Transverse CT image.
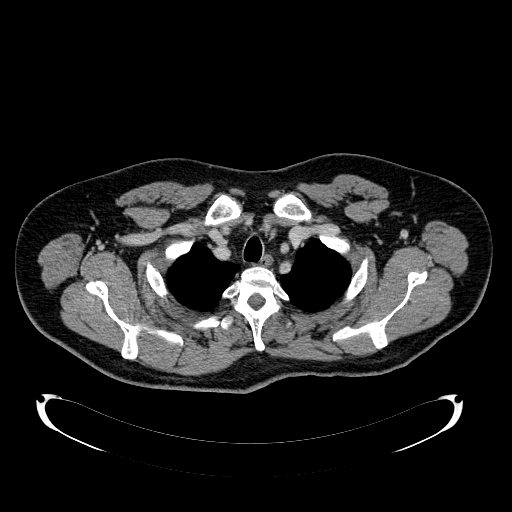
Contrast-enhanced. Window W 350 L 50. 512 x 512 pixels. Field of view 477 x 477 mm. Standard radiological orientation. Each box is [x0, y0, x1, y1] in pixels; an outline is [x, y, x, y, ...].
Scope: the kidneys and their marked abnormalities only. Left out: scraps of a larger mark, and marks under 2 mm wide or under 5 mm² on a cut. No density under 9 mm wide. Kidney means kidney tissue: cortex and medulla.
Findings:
This slice is about 23 cm above the level of the kidneys and shows no kidney.